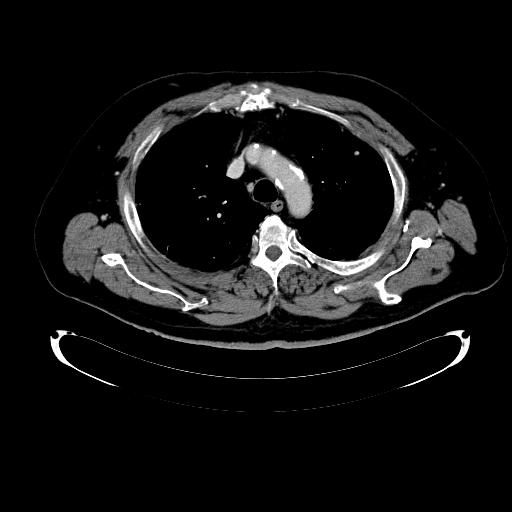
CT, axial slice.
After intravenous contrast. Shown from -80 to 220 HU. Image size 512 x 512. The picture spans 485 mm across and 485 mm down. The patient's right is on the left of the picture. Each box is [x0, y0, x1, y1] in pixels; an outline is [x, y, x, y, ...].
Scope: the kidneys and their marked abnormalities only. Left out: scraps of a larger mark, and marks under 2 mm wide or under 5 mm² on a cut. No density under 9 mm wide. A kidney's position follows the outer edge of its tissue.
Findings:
The slice lies above the level of the kidneys, by about 21 cm; no kidney tissue is cut.